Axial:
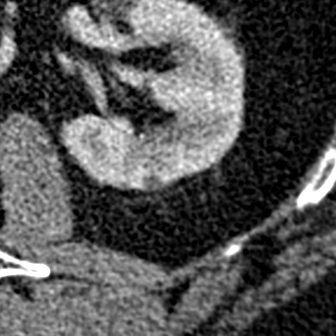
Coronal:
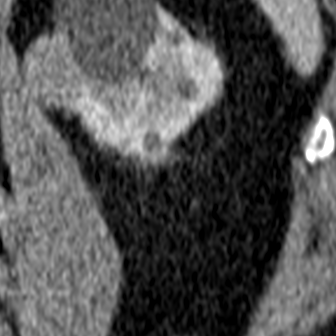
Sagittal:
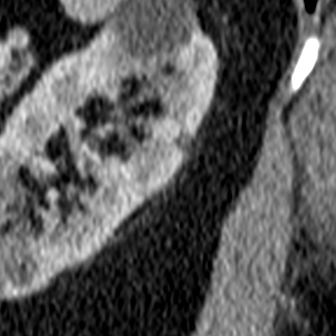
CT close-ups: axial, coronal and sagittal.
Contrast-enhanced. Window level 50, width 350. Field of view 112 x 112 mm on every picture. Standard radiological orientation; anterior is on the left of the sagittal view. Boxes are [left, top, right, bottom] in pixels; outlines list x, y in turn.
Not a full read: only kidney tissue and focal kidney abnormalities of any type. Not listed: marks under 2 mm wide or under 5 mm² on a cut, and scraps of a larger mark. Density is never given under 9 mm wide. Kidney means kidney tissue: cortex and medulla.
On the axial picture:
Left kidney tissue: outline [140, 0, 187, 0, 198, 5, 204, 13, 210, 14, 213, 19, 231, 35, 232, 41, 236, 45, 236, 49, 241, 52, 241, 57, 243, 59, 243, 125, 241, 127, 241, 132, 236, 135, 231, 149, 226, 152, 222, 156, 222, 160, 219, 163, 215, 163, 210, 170, 184, 175, 181, 180, 167, 187, 161, 185, 161, 179, 155, 173, 151, 173, 141, 178, 141, 188, 138, 189, 136, 187, 121, 187, 117, 184, 108, 184, 94, 179, 93, 176, 73, 158, 72, 153, 66, 149, 63, 141, 63, 129, 68, 126, 73, 119, 78, 119, 80, 117, 119, 117, 121, 119, 126, 119, 137, 133, 152, 133, 168, 127, 171, 114, 167, 110, 161, 109, 154, 90, 165, 88, 170, 83, 171, 75, 175, 73, 179, 64, 178, 58, 175, 54, 175, 48, 169, 44, 163, 44, 161, 46, 138, 46, 136, 44, 136, 40, 129, 30, 126, 20, 129, 14, 140, 3], cut through its interpolar region.
Lesion of the left kidney, at [89, 0, 142, 20]; cut off by the picture's edge. The left kidney has a lesion of 8 by 7 mm, posterior part, at [138, 171, 163, 193].
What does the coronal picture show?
Left kidney tissue: outline [159, 9, 163, 9, 198, 43, 212, 50, 220, 78, 219, 97, 216, 103, 199, 117, 166, 155, 161, 154, 158, 132, 151, 129, 146, 132, 141, 144, 146, 155, 144, 157, 128, 156, 96, 138, 82, 120, 74, 114, 72, 108, 79, 102, 79, 91, 84, 81, 89, 80, 94, 90, 99, 93, 111, 85, 124, 83, 143, 68, 149, 51, 160, 31, 161, 22].
Lesion of the left kidney, outline [56, 0, 154, 0, 158, 6, 161, 29, 158, 39, 150, 50, 144, 68, 126, 83, 113, 85, 102, 93, 94, 92, 90, 82, 87, 80, 86, 81, 79, 94, 79, 104, 76, 106, 39, 106, 30, 90, 23, 62, 26, 57, 28, 46, 35, 43, 44, 35, 55, 35, 62, 43, 66, 41, 56, 21, 54, 9]; cut off by the picture's edge. The left kidney has a lesion of 9 by 7 mm, at [139, 127, 164, 157].
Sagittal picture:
Left kidney tissue: outline [108, 20, 111, 21, 110, 36, 115, 50, 132, 58, 151, 62, 168, 61, 193, 41, 196, 27, 198, 25, 202, 26, 217, 54, 215, 90, 203, 118, 203, 123, 195, 134, 190, 135, 183, 129, 178, 131, 174, 144, 181, 152, 182, 159, 175, 172, 162, 188, 135, 210, 112, 235, 104, 248, 83, 267, 69, 269, 55, 278, 49, 286, 45, 286, 37, 293, 32, 293, 32, 279, 39, 274, 39, 269, 36, 264, 6, 264, 3, 267, 5, 276, 0, 277, 0, 135, 4, 131, 15, 108, 25, 100, 40, 80, 69, 53, 77, 52, 98, 28] (cut off by the picture's edge).
Left renal lesion, at [0, 261, 41, 297]; partly outside the picture. Left renal lesion, at [108, 0, 200, 64]; cut off by the picture's edge. Lesion of the left kidney, posterior part, 9 by 6 mm, at [172, 127, 193, 158].
The lesion at [138, 171, 163, 193] (axial), [139, 127, 164, 157] (coronal) and [172, 127, 193, 158] (sagittal) is one and the same: left kidney, posterior upper pole, 7 x 6 x 9 mm (transverse x AP x craniocaudal).